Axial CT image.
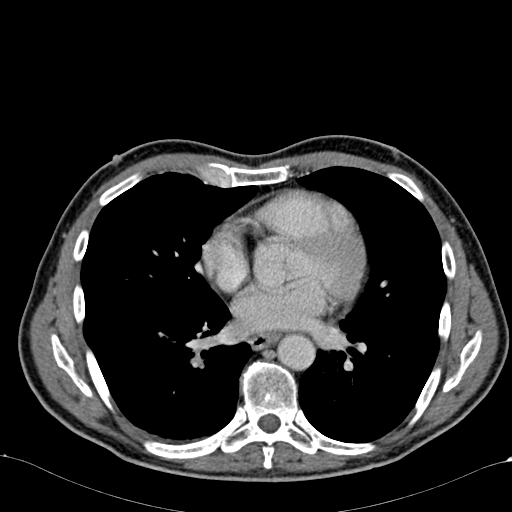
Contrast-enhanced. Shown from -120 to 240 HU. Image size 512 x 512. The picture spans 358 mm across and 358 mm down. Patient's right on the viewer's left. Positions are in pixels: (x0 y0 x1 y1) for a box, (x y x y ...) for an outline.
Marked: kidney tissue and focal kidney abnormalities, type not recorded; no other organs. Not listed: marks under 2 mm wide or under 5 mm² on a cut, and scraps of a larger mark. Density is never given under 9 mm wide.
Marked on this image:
The slice lies above the level of the kidney, by about 12 cm; no kidney tissue is cut.